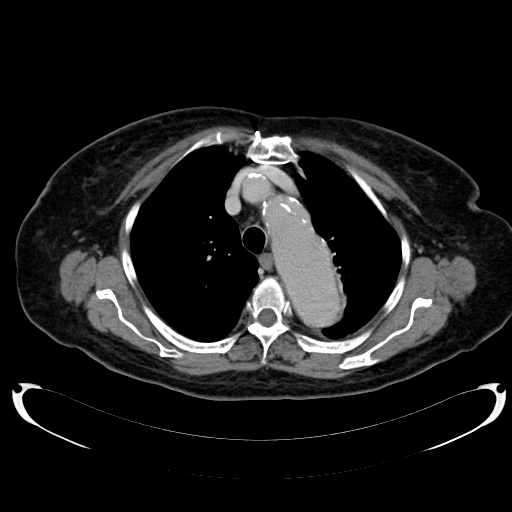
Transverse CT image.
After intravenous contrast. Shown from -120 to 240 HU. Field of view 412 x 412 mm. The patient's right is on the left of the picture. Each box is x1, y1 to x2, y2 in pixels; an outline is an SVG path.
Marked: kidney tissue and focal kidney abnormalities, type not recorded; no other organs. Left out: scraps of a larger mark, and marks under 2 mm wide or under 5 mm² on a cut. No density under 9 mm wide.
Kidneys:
This slice is roughly 19 cm above the level of the kidneys and shows no kidney.